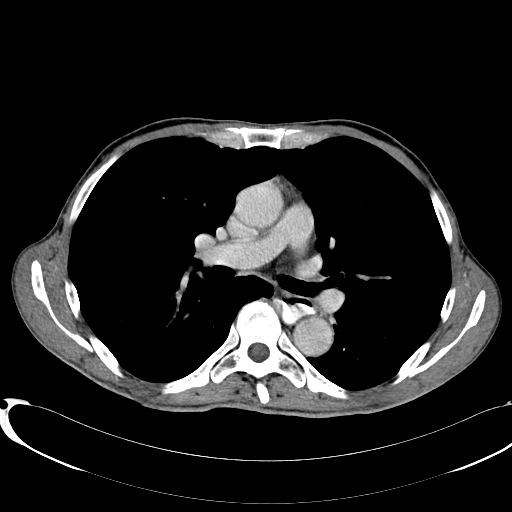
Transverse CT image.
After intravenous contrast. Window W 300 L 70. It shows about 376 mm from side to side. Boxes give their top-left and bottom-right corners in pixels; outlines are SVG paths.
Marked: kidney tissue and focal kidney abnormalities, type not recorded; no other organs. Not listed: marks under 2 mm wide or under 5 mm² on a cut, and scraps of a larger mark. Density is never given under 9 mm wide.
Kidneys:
No kidney is on this slice, which lies about 13 cm above the level of the kidneys.